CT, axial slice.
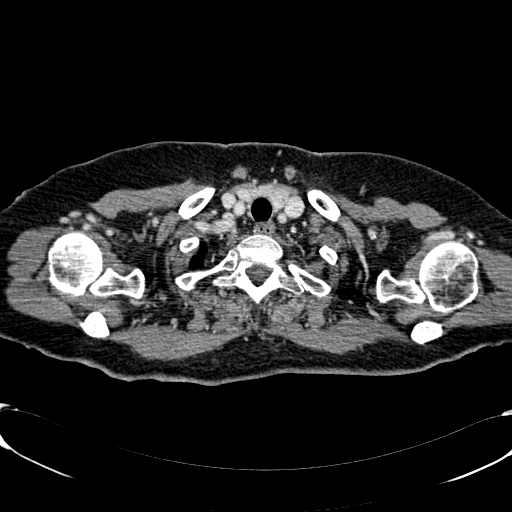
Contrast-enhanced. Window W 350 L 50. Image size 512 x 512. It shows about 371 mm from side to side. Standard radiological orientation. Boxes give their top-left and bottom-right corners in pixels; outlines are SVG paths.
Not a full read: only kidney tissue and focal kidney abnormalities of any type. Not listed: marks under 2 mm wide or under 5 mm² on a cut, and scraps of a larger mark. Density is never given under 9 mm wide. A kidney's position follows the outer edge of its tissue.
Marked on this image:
No kidney is on this slice, which lies roughly 23 cm above the level of the kidneys.